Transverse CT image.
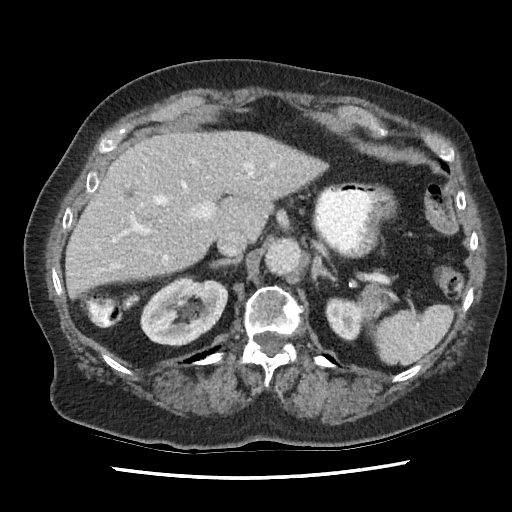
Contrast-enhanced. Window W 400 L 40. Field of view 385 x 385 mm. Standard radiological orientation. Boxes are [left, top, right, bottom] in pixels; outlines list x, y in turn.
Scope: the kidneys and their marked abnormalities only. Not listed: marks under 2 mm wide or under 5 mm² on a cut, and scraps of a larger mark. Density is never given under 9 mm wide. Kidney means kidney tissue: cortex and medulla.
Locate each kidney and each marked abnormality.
Right kidney tissue: outline [184, 279, 192, 279, 199, 284, 203, 281, 214, 281, 223, 285, 228, 292, 228, 300, 226, 306, 224, 307, 224, 311, 222, 312, 218, 320, 210, 330, 196, 338, 190, 344, 183, 346, 168, 346, 164, 344, 157, 344, 157, 342, 152, 340, 142, 330, 141, 317, 143, 311, 151, 297, 157, 292, 178, 280]. Left kidney tissue: outline [332, 299, 350, 300, 361, 310, 362, 323, 360, 333, 359, 336, 353, 340, 342, 339, 333, 330, 326, 316, 328, 302], cut through its upper pole.
No focal lesion is recorded in either kidney on this cut.